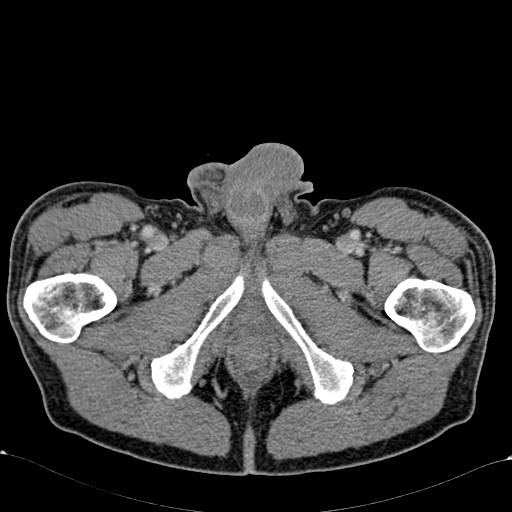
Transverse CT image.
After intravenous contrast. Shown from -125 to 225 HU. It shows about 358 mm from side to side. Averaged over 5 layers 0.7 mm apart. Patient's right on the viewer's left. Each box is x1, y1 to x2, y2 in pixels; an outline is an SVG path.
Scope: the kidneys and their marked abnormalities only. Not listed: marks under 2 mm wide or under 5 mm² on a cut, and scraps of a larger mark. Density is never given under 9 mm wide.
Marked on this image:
No kidney is on this slice, which lies about 21 cm below the level of the kidney.